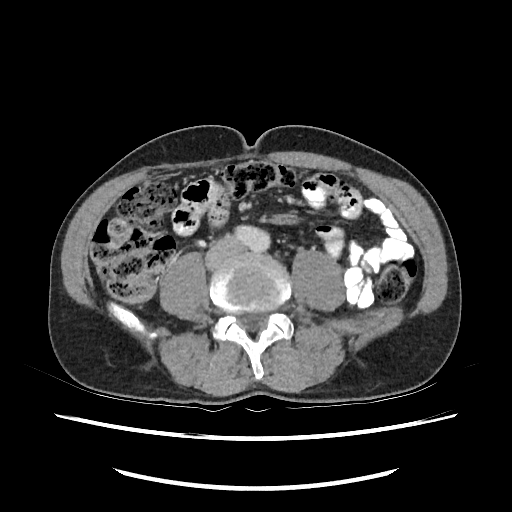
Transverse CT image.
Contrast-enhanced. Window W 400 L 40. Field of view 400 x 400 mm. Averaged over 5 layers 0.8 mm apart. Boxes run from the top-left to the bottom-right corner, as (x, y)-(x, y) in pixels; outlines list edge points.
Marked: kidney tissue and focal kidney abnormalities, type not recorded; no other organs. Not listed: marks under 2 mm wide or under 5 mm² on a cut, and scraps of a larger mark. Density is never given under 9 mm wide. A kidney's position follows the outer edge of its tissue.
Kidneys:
This slice is roughly 3 cm below the level of the kidneys and shows no kidney.